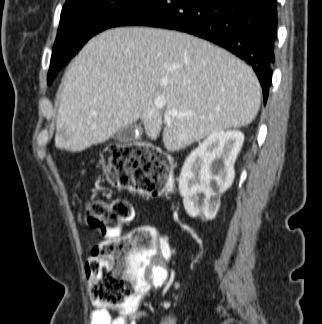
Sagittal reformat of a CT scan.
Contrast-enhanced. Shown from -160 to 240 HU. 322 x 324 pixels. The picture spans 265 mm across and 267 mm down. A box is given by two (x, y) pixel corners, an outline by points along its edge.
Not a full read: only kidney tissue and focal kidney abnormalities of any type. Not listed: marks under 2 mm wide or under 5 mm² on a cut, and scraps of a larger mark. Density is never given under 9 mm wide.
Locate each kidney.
Right kidney tissue: outline (230, 129) (235, 131) (241, 131) (244, 135) (244, 142) (241, 145) (237, 162) (234, 165) (234, 178) (232, 180) (232, 185) (224, 193) (219, 193) (215, 198) (214, 199) (219, 206) (215, 218) (206, 220) (204, 218) (193, 217) (187, 213) (183, 204) (183, 198) (180, 193) (179, 180) (183, 164) (186, 161) (187, 157) (199, 145) (200, 142) (202, 142) (209, 135) (215, 131) (228, 131).
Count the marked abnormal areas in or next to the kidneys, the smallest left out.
None.
No focal abnormality is recorded in the right kidney on this cut.